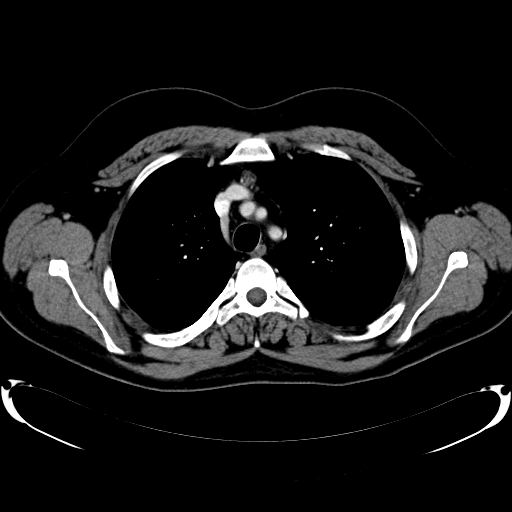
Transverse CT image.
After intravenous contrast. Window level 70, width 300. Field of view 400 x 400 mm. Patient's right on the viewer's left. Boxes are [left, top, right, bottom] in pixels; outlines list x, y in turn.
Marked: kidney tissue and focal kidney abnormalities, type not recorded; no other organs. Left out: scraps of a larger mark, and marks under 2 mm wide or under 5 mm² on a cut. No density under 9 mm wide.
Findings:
This slice is roughly 22 cm above the level of the kidneys and shows no kidney.